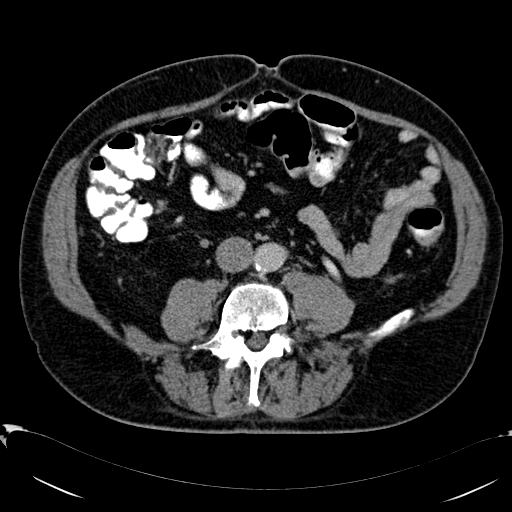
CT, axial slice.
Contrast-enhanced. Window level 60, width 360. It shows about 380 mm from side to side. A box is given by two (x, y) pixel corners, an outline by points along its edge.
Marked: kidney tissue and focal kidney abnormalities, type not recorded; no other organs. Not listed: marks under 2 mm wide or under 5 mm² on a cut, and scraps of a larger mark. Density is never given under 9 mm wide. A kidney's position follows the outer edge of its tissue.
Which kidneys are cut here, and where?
No kidney is on this slice, which lies less than 3 cm below the level of the kidney.
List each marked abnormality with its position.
None.